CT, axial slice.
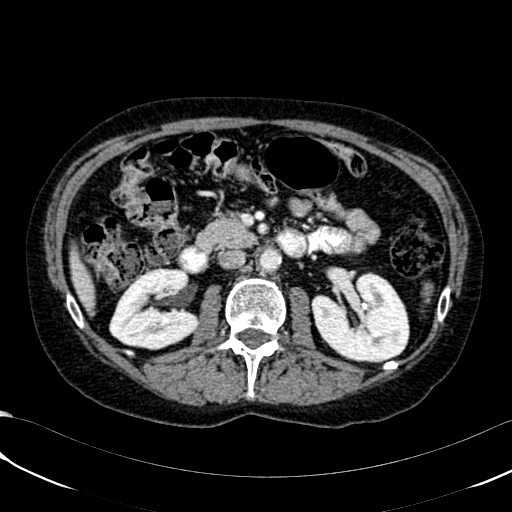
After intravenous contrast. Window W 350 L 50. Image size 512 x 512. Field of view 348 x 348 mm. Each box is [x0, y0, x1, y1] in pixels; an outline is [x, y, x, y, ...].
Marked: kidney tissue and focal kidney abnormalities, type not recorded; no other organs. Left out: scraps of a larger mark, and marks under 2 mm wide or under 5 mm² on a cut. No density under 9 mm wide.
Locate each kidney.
Right kidney tissue: outline [159, 269, 174, 269, 175, 271, 183, 272, 188, 277, 188, 283, 183, 290, 174, 290, 178, 288, 171, 286, 168, 287, 164, 291, 164, 293, 152, 294, 146, 300, 142, 307, 142, 309, 145, 312, 148, 310, 155, 310, 162, 311, 165, 313, 173, 311, 189, 313, 196, 318, 197, 324, 189, 335, 168, 347, 158, 350, 150, 350, 149, 348, 145, 347, 130, 346, 129, 344, 124, 343, 111, 334, 109, 331, 109, 323, 118, 301, 126, 293, 128, 289, 145, 274]; the slice crosses its mid portion. Left kidney tissue: outline [364, 275, 376, 275, 386, 281, 398, 295, 406, 309, 409, 319, 408, 339, 405, 346, 400, 351, 401, 353, 396, 357, 382, 360, 381, 362, 350, 359, 337, 353, 318, 331, 313, 316, 313, 300, 317, 296, 328, 297, 336, 301, 345, 311, 349, 319, 349, 325, 353, 328, 353, 330, 356, 332, 361, 331, 364, 327, 363, 315, 368, 308, 372, 306, 362, 297, 358, 290, 357, 284, 359, 278]; the slice crosses its mid portion.
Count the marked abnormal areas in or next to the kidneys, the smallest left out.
None.
No abnormality is recorded in either kidney on this cut.